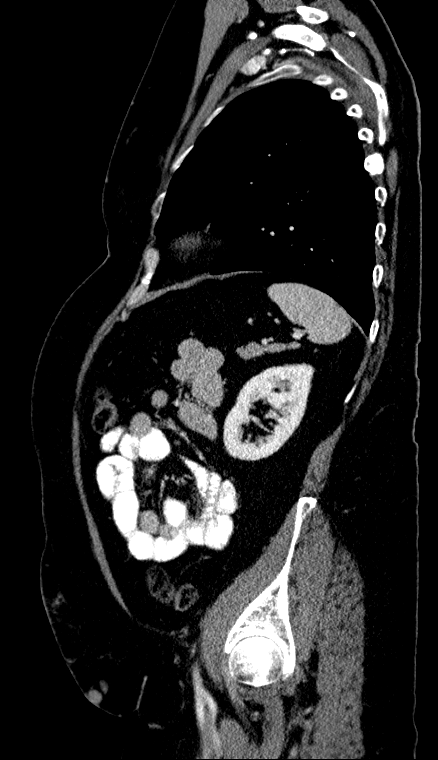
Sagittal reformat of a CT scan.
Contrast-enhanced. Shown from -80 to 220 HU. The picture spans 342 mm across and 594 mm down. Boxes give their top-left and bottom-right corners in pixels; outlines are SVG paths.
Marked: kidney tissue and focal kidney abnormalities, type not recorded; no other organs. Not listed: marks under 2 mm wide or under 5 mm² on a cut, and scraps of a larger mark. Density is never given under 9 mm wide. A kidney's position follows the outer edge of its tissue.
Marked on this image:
Left kidney tissue: x1=222 y1=362 x2=316 y2=463.